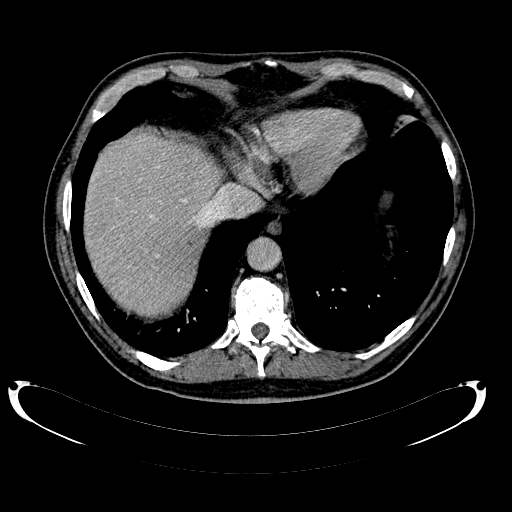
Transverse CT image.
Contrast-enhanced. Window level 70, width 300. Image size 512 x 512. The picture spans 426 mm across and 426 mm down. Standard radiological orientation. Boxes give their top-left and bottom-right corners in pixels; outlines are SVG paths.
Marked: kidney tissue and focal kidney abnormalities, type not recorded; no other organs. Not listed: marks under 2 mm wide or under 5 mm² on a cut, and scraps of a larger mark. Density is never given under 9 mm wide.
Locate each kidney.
No kidney is on this slice, which lies about 4 cm above the level of the kidneys.
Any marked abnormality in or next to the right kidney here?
No.
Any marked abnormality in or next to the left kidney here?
No.